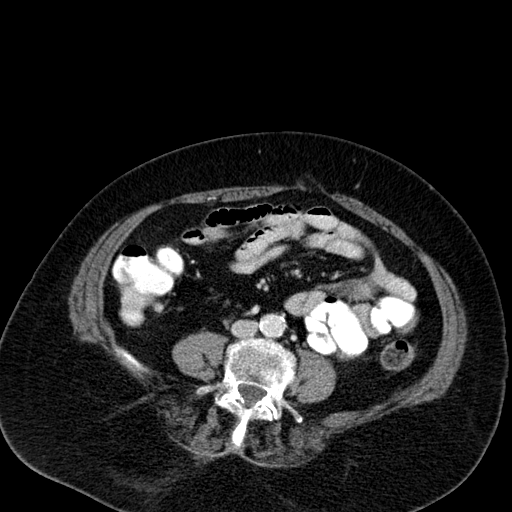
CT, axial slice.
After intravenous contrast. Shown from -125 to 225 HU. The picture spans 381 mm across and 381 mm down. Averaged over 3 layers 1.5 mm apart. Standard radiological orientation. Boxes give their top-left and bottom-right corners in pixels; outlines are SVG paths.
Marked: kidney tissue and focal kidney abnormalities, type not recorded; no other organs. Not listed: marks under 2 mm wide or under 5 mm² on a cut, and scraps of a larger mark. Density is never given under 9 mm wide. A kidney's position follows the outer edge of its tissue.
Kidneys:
The slice lies below the level of the kidneys, by less than 3 cm; no kidney tissue is cut.